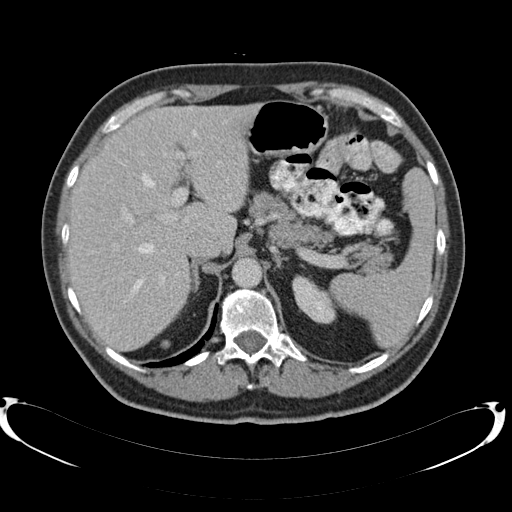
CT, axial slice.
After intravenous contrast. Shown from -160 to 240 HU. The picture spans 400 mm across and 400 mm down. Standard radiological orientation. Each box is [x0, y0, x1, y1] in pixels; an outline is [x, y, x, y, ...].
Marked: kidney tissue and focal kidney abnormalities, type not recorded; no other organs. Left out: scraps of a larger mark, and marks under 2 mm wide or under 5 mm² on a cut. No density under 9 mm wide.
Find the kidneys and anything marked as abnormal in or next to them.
No right kidney on this image. Left kidney tissue: outline [298, 277, 308, 279, 321, 290, 326, 292, 326, 295, 329, 297, 335, 309, 335, 317, 329, 324, 317, 323, 303, 312, 298, 306, 293, 292, 293, 281], cut through its upper pole.
The left kidney shows no marked abnormality here.